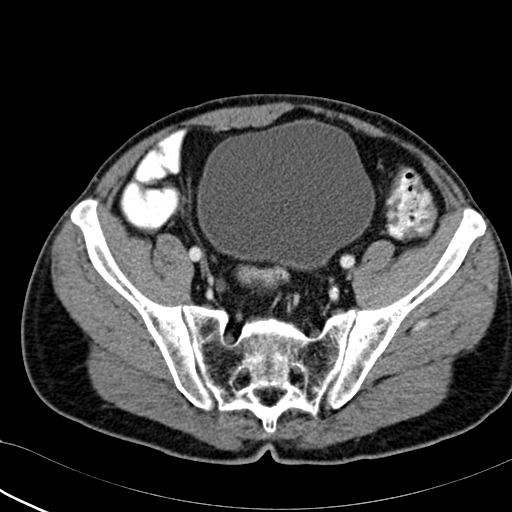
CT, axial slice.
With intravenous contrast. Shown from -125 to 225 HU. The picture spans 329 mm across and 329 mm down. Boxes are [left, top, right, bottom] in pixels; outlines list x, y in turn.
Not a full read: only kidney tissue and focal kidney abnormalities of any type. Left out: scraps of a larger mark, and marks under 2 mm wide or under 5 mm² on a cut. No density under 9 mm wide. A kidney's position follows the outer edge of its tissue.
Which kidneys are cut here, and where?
No kidney is on this slice, which lies about 10 cm below the level of the kidney.
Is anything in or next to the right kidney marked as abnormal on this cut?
No.
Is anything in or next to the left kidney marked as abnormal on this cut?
No.